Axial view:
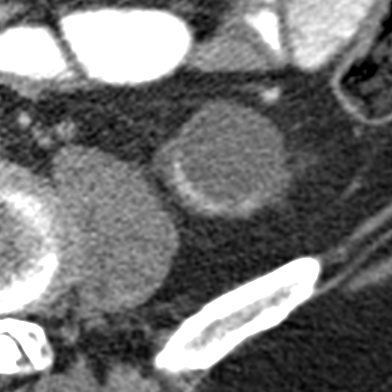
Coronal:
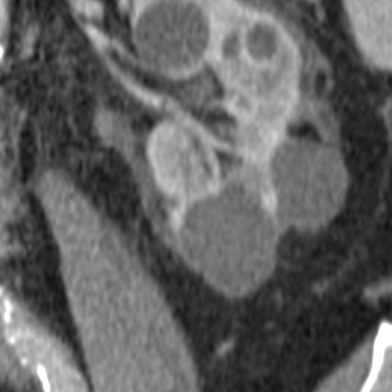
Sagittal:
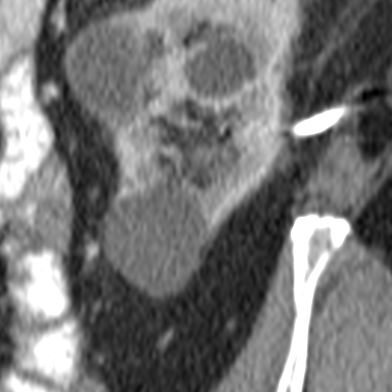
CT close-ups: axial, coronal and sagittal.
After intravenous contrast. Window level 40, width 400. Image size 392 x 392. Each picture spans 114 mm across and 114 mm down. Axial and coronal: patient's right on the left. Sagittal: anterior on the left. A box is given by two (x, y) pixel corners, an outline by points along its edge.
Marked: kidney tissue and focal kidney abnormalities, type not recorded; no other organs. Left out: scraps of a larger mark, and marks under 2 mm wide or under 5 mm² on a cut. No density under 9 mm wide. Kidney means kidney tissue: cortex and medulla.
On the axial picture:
Left kidney tissue: outline (177, 127) (181, 129) (177, 146) (180, 150) (180, 167) (183, 171) (183, 177) (200, 194) (203, 194) (209, 200) (224, 203) (227, 206) (243, 206) (252, 200) (260, 203) (270, 203) (270, 207) (265, 212) (240, 221) (213, 221) (192, 214) (178, 200) (168, 181) (157, 173) (157, 150), cut through its lower pole.
| Finding and side | Description | Size on this cut | Attenuation | Position |
|---|---|---|---|---|
| focal lesion, left kidney | - | 3.5 x 2.9 cm | average density 20 HU | (175, 100)-(288, 208) |
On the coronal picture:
Left kidney tissue: outline (198, 0) (237, 0) (246, 7) (257, 8) (265, 13) (291, 14) (294, 18) (294, 26) (305, 42) (305, 93) (307, 105) (291, 123) (296, 129) (290, 133) (296, 137) (295, 142) (291, 142) (277, 151) (270, 169) (269, 176) (272, 188) (278, 195) (278, 208) (276, 211) (270, 213) (257, 194) (247, 193) (241, 189) (224, 189) (219, 193) (210, 194) (188, 207) (181, 222) (180, 233) (172, 238) (175, 246) (172, 250) (160, 239) (154, 228) (155, 221) (163, 219) (169, 211) (160, 197) (153, 177) (149, 155) (145, 151) (145, 142) (150, 132) (158, 122) (181, 112) (200, 118) (198, 130) (202, 135) (223, 135) (227, 132) (229, 123) (238, 118) (219, 103) (219, 87) (215, 72) (208, 69) (191, 68) (190, 65) (201, 52) (209, 31) (204, 7).
| Finding and side | Description | Size on this cut | Attenuation | Position |
|---|---|---|---|---|
| focal lesion, left kidney | medial part | 2.1 x 0.9 cm | - | outline (126, 132) (143, 138) (142, 141) (137, 142) (135, 144) (135, 146) (139, 152) (145, 153) (149, 156) (153, 170) (152, 176) (156, 180) (157, 186) (155, 190) (158, 197) (156, 198) (140, 198) (136, 192) (137, 181) (122, 155) (121, 145) (119, 141) (121, 134) |
| focal lesion, left kidney | cut off by the picture's edge | - | - | (129, 0)-(211, 72) |
| focal lesion, left kidney | lateral lower pole | 5.5 x 3.2 cm | - | outline (290, 142) (322, 142) (341, 155) (349, 174) (349, 184) (343, 207) (324, 229) (311, 235) (299, 233) (291, 225) (284, 225) (279, 233) (278, 253) (272, 274) (263, 285) (244, 301) (226, 301) (202, 282) (181, 260) (172, 237) (180, 232) (180, 223) (188, 205) (208, 194) (217, 193) (225, 188) (240, 188) (249, 193) (259, 194) (266, 207) (271, 213) (273, 213) (278, 206) (278, 197) (272, 191) (269, 170) (277, 149) |
| focal lesion, left kidney | - | 2.2 x 1.6 cm | - | outline (255, 23) (272, 24) (281, 43) (283, 61) (281, 76) (277, 93) (271, 97) (254, 91) (246, 83) (240, 71) (242, 68) (271, 69) (275, 66) (275, 61) (244, 61) (225, 57) (226, 38) (228, 35) (236, 36) (240, 45) (239, 51) (242, 54) (245, 52) (242, 46) (248, 42) (248, 30) |
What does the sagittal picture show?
Left kidney tissue: outline (155, 0) (295, 0) (295, 10) (300, 19) (300, 27) (292, 44) (291, 62) (287, 71) (286, 93) (289, 107) (289, 146) (280, 164) (262, 181) (250, 197) (233, 211) (221, 232) (209, 243) (206, 254) (200, 252) (206, 236) (205, 216) (202, 208) (188, 197) (182, 186) (184, 183) (196, 188) (206, 188) (215, 176) (227, 172) (235, 164) (235, 140) (231, 124) (227, 119) (229, 114) (227, 112) (204, 111) (191, 100) (168, 103) (166, 110) (154, 116) (151, 118) (153, 120) (201, 123) (197, 126) (169, 126) (164, 129) (164, 134) (169, 140) (162, 155) (160, 165) (165, 169) (172, 181) (176, 183) (175, 188) (155, 188) (143, 194) (132, 193) (131, 191) (119, 203) (112, 203) (115, 189) (121, 187) (130, 189) (135, 184) (131, 179) (120, 176) (120, 161) (111, 137) (118, 134) (131, 122) (140, 110) (142, 99) (137, 94) (138, 86) (150, 62) (164, 57) (164, 48) (161, 36) (150, 29) (144, 31) (145, 42) (138, 43) (131, 36) (132, 32) (128, 26) (100, 24) (99, 19) (108, 13) (120, 13) (129, 8) (148, 7).
| Finding and side | Description | Size on this cut | Attenuation | Position |
|---|---|---|---|---|
| focal lesion, left kidney | anterior part | 3.3 x 3.0 cm | - | (61, 22)-(167, 137) |
| focal lesion, left kidney | anterior lower pole | 3.4 x 3.0 cm | - | (101, 186)-(208, 304) |
| focal lesion, left kidney | anterior part | - | - | (116, 176)-(138, 190) |
| focal lesion, left kidney | - | 2.2 x 1.7 cm | - | (181, 36)-(256, 101) |
The focal lesion at (175, 100)-(288, 208) (axial), (170, 140)-(351, 304) (coronal) and (101, 186)-(208, 304) (sagittal) is one and the same: left kidney, anterolateral lower pole, transverse 51 mm, AP 30 mm, craniocaudal 46 mm.